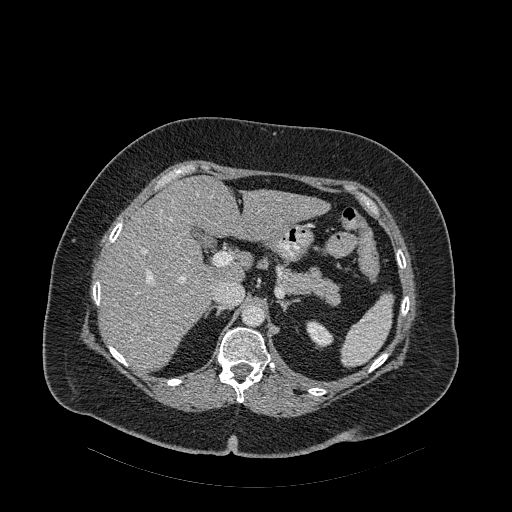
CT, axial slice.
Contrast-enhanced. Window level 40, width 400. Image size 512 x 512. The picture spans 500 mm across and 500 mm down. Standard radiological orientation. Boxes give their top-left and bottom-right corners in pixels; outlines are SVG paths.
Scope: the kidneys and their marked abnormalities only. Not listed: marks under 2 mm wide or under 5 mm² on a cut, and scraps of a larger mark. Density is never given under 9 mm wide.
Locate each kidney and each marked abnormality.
The right kidney is not seen on this cut. The left renal parenchyma is at x1=305 y1=320 x2=335 y2=348; the slice crosses its upper third.
No focal abnormality is marked in the left kidney on this image.